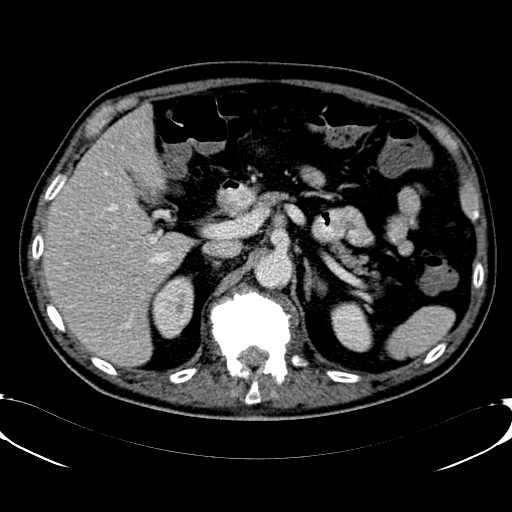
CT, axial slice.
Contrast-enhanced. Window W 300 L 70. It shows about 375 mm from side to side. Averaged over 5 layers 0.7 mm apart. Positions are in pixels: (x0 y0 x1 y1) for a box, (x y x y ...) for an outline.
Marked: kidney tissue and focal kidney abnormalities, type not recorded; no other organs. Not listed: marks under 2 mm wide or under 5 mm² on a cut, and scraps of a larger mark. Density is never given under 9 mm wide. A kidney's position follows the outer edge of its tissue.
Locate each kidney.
Right kidney tissue: outline (179 277 186 278 192 285 194 294 193 312 187 325 180 333 174 337 165 337 160 333 154 322 153 304 163 287 172 279), at the level of its upper pole. Left kidney tissue: outline (348 303 356 304 360 307 369 326 371 332 371 346 367 350 355 351 346 347 337 338 335 333 331 313 333 309 337 306); the slice crosses its upper pole.
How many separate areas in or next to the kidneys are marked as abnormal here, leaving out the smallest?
None.
No focal abnormality is recorded in either kidney on this cut.